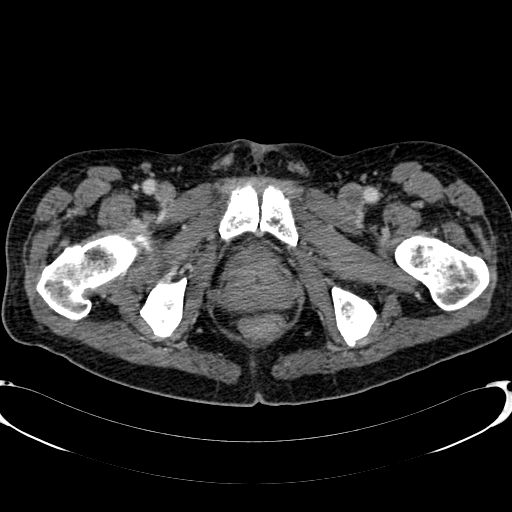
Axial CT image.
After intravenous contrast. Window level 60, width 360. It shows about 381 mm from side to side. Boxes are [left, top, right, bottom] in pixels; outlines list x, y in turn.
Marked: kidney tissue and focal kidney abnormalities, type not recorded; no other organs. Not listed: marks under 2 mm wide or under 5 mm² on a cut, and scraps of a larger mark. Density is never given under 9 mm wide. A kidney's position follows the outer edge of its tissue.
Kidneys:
No kidney is on this slice, which lies about 22 cm below the level of the kidneys.